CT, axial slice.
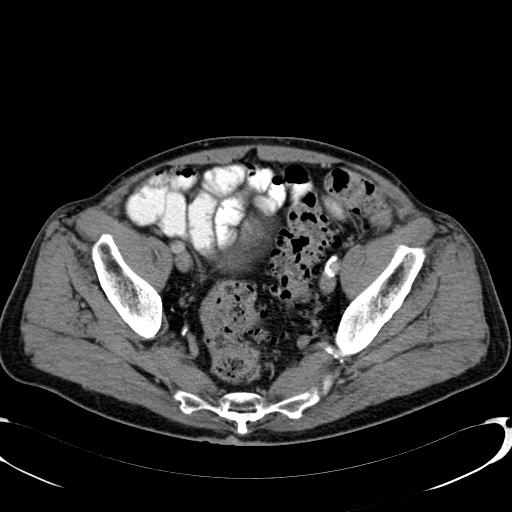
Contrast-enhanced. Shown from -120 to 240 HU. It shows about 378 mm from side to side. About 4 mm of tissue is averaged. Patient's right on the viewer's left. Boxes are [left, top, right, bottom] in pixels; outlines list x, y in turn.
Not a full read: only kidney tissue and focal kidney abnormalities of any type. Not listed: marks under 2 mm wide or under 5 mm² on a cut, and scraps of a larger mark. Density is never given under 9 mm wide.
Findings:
The slice lies below the level of the kidneys, by about 9 cm; no kidney tissue is cut.